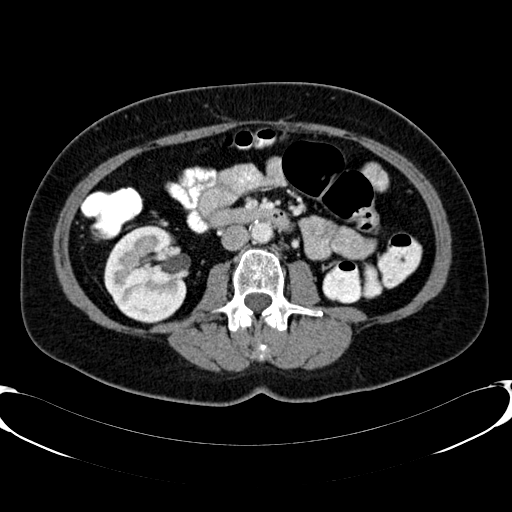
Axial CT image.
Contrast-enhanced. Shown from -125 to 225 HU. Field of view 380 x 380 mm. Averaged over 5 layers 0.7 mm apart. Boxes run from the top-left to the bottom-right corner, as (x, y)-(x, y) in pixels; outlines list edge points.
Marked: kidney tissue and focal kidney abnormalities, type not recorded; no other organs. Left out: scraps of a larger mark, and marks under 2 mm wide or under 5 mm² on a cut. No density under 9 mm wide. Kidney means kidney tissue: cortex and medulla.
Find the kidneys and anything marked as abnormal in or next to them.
Right kidney tissue: (102, 224)-(189, 325), at the level of its mid portion. The left kidney is absent.
The right kidney shows no marked lesion here.